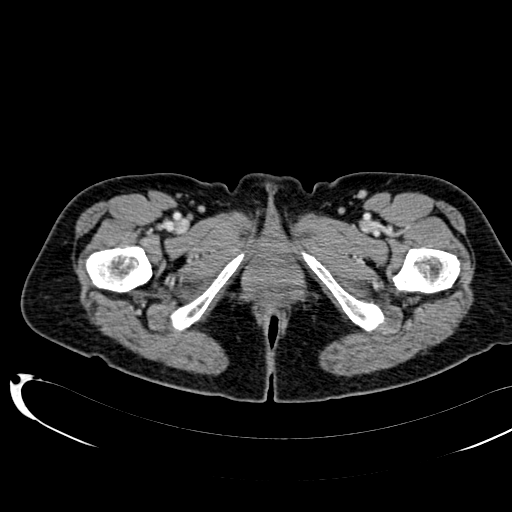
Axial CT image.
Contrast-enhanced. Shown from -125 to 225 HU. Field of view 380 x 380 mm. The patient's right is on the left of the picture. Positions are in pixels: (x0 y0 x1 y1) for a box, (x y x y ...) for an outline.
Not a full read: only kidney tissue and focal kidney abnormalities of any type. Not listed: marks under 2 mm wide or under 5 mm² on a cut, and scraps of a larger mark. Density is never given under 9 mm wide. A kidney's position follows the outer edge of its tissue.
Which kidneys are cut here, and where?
The slice lies below the level of the kidneys, by roughly 22 cm; no kidney tissue is cut.
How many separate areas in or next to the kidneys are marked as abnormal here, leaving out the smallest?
None.